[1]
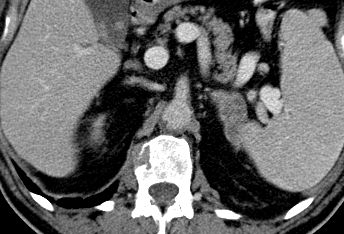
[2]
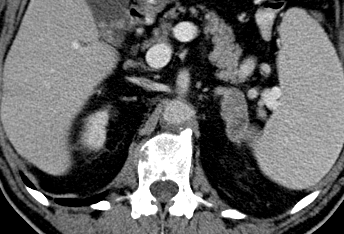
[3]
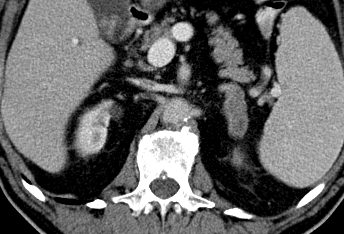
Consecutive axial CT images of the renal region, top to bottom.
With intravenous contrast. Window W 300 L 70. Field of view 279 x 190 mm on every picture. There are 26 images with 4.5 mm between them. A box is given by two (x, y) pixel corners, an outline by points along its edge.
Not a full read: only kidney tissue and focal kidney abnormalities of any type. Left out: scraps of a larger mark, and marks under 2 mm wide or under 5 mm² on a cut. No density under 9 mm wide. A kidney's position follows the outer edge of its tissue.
Right kidney: first seen on image 1. The left kidney comes into view on image 3. Image 3: right kidney (71, 98)-(118, 159) and left kidney (229, 147)-(246, 169). The right kidney shows a lesion that goes on past image 3.
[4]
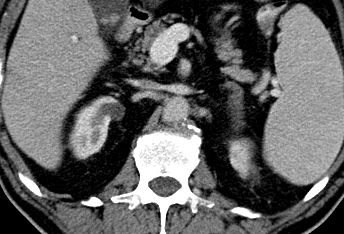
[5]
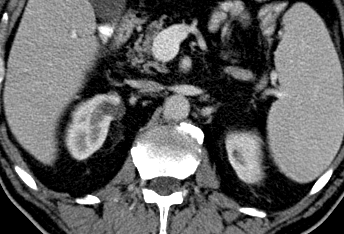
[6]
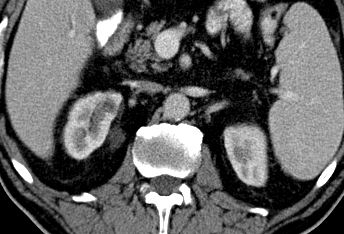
On image 5, right kidney outline (98, 94) (113, 94) (119, 97) (124, 104) (121, 103) (118, 106) (114, 106) (106, 102) (101, 107) (101, 109) (105, 114) (114, 117) (110, 125) (107, 137) (96, 152) (88, 158) (78, 160) (74, 158) (67, 147) (67, 132) (69, 124) (75, 109) (85, 100) and left kidney (223, 130)-(264, 187). Lesion of the left kidney, medial upper third, 6 x 4 mm, seen on image 5, (232, 149)-(238, 158). Lesion of the right kidney, anteromedial upper third, 19 x 15 mm, seen from image 3 to 6; on image 4 it is at (101, 102)-(126, 121); mean about 10 HU, close to water in density. A further lesion on the right goes on past image 6.
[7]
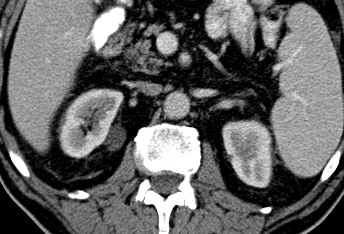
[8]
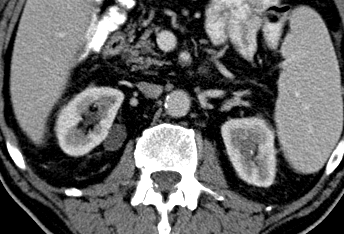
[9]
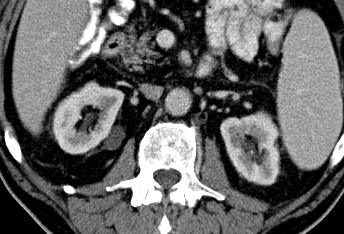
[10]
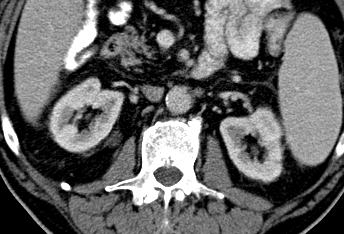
On image 8, right kidney outline (89, 87) (116, 88) (113, 90) (124, 94) (122, 108) (105, 138) (95, 148) (82, 155) (68, 155) (69, 154) (62, 148) (58, 139) (57, 116) (70, 98) (79, 91) and left kidney (219, 115)-(279, 189). The left kidney has a lesion of 6 x 4 mm, medial upper third, seen on image 7, (227, 154)-(233, 162). 23 x 14 mm lesion of the right kidney, posteromedial upper third, on images 5 to 10, widest on image 8 at (104, 124)-(127, 152); about 15 HU inside, close to water in density, darker than the nearby kidney tissue (about 140 HU).
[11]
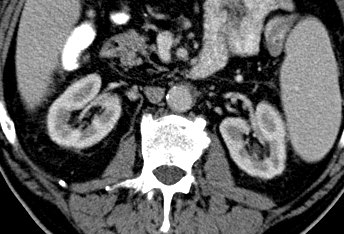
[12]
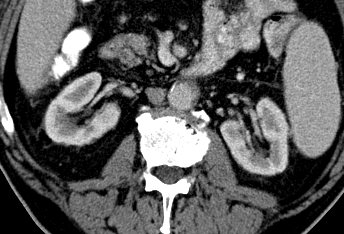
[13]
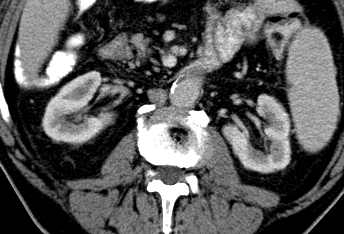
Image 13: right kidney (41, 70)-(112, 145) and left kidney (221, 93)-(293, 176).
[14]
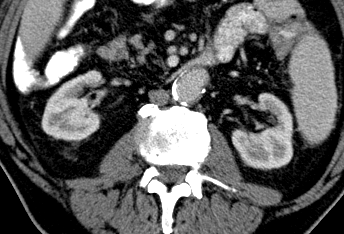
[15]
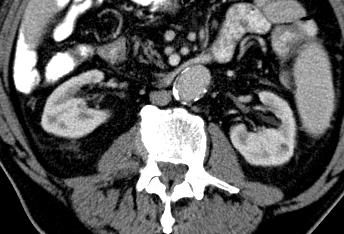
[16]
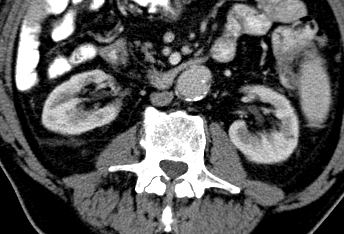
On image 14, right kidney (40, 69)-(104, 143) and left kidney (229, 90)-(295, 172). Lesion of the left kidney, posterolateral middle third, 6 x 5 mm, on image 15 at (281, 143)-(290, 152). Left renal lesion, seen on image 16, (290, 134)-(295, 139); smaller than 5 mm in this plane.
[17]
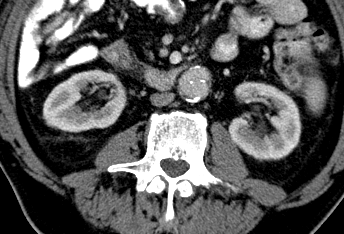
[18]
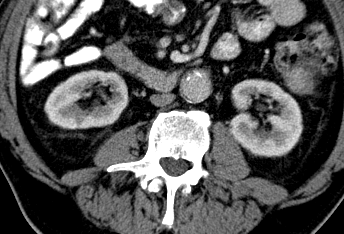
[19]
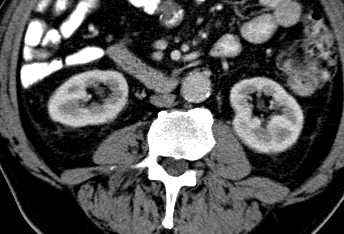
Image 17: right kidney (42, 68)-(127, 134) and left kidney (227, 80)-(302, 162).
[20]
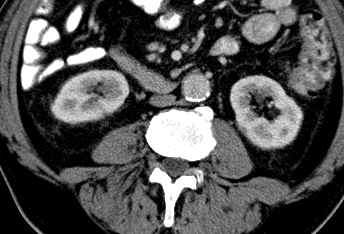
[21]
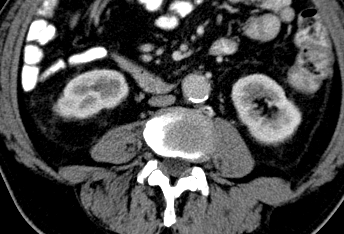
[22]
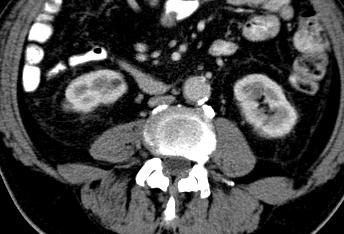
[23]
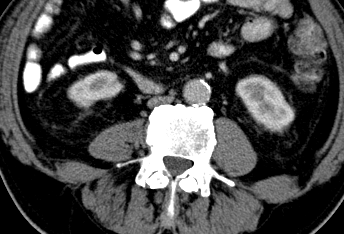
On image 23, right kidney (68, 69)-(123, 107) and left kidney (234, 73)-(298, 135). The left kidney has a lesion of 5 x 4 mm, posterolateral part, at the junction of the lower third and middle third, seen on image 20, (281, 128)-(288, 135). The right kidney has a lesion of 7 x 6 mm, medial lower third, seen on image 22, (111, 78)-(122, 88). 7 x 4 mm lesion of the left kidney, posterior lower third, on images 21 to 22, widest on image 22 at (262, 120)-(269, 126).
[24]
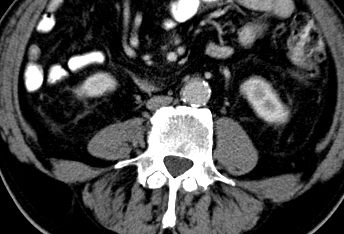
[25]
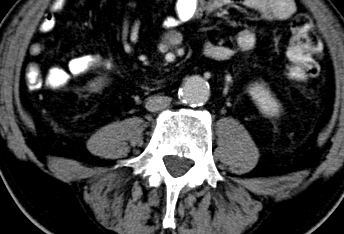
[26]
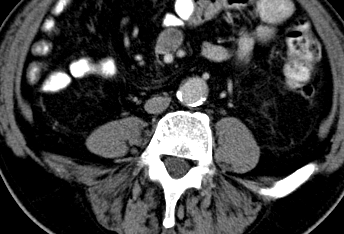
Image 25: right kidney (88, 76)-(107, 92) and left kidney (244, 80)-(285, 120). No lesion is marked on images 24 to 26. The left kidney ends on image 25. The right kidney ends on image 25.
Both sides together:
Right kidney: about 12 cm long, about 170 mL of kidney tissue, three marked lesions.
The left kidney measures about 12.5 cm from pole to pole (tissue volume about 170 mL), with six marked lesions.